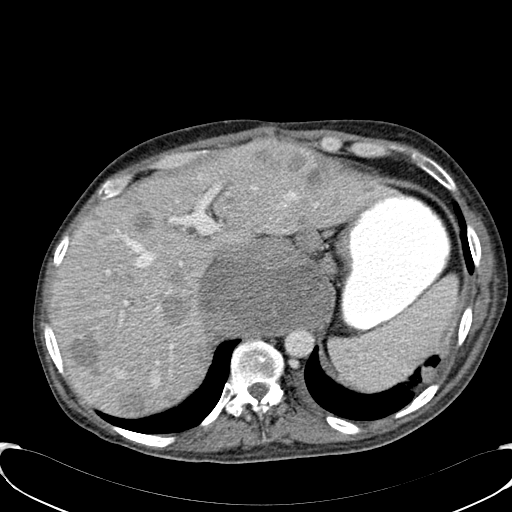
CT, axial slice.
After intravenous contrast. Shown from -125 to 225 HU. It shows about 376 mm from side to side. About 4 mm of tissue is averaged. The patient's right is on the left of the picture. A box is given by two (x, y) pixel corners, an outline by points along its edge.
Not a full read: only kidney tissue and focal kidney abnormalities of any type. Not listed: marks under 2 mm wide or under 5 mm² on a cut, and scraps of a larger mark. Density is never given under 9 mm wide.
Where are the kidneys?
No kidney is on this slice, which lies roughly 4 cm above the level of the kidneys.
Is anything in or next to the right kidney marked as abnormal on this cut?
No.
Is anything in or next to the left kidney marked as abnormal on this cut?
No.